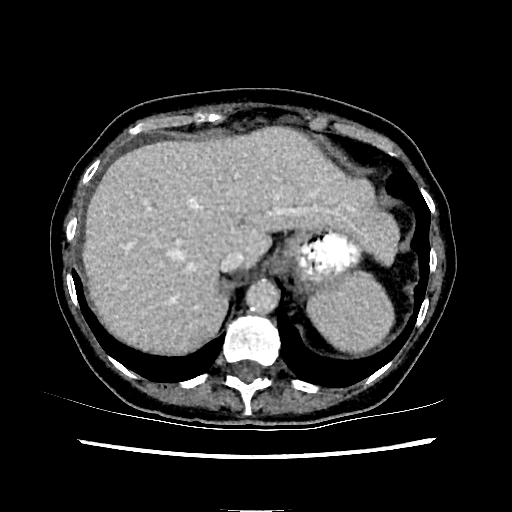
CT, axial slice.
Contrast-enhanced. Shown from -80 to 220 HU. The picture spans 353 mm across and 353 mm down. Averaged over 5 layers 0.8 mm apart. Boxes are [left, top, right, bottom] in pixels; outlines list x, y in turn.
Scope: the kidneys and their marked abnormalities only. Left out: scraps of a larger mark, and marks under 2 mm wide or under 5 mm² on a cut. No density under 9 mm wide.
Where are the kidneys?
The slice lies above the level of the kidneys, by less than 3 cm; no kidney tissue is cut.
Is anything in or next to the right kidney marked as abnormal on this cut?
No.
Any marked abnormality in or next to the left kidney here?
No.